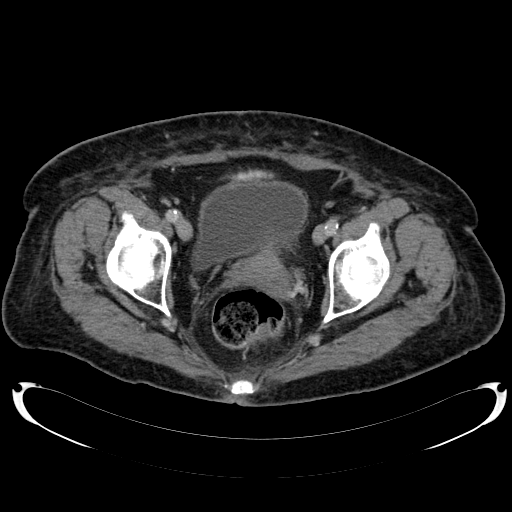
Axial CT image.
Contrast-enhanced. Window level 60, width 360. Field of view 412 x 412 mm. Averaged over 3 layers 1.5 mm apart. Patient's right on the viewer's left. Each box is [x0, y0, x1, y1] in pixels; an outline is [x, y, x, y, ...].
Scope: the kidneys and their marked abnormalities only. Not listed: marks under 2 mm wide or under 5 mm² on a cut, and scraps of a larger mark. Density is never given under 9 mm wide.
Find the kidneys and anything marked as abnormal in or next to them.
The slice lies below the level of the kidneys, by about 14 cm; no kidney tissue is cut.